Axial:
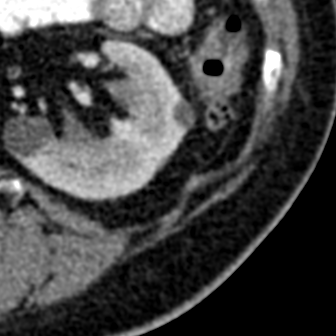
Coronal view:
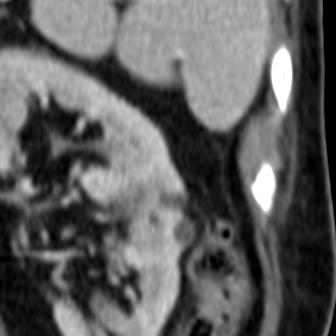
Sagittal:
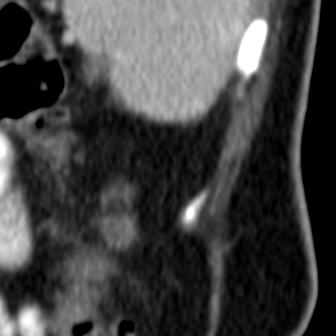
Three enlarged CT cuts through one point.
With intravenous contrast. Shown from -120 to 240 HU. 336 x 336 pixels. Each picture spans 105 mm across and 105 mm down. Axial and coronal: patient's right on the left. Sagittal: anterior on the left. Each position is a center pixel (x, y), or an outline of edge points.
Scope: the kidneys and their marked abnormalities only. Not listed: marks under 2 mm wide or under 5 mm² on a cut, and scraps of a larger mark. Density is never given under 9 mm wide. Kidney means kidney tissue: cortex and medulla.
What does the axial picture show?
Left kidney tissue: outline (113, 40) (127, 42) (141, 49) (151, 55) (166, 70) (174, 86) (178, 88) (181, 97) (181, 102) (174, 111) (174, 118) (185, 132) (183, 134) (183, 141) (179, 143) (178, 148) (168, 156) (153, 177) (139, 191) (133, 191) (119, 198) (82, 198) (44, 183) (22, 162) (26, 157) (34, 155) (55, 138) (62, 142) (96, 142) (107, 132) (107, 126) (114, 116) (118, 116) (124, 112) (125, 108) (120, 100) (120, 80) (101, 57) (101, 47); the slice crosses its mid portion.
The left kidney has an abnormality of 16 by 14 mm, medial part, at center (28, 138); about 10 HU inside, near water density, lower than the kidney tissue beside it (about 105 HU).
11 by 7 mm abnormality of the left kidney, lateral part, at center (185, 114).
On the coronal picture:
Left kidney tissue: outline (5, 49) (18, 49) (43, 54) (62, 63) (75, 72) (89, 75) (109, 92) (115, 93) (124, 101) (131, 104) (153, 124) (165, 142) (168, 157) (183, 181) (185, 191) (179, 194) (165, 194) (162, 197) (162, 200) (168, 207) (182, 208) (184, 211) (175, 229) (175, 236) (181, 246) (179, 258) (179, 294) (172, 313) (159, 335) (62, 335) (62, 331) (55, 320) (54, 314) (55, 301) (58, 298) (70, 299) (78, 309) (82, 310) (88, 316) (92, 315) (98, 300) (105, 300) (116, 309) (124, 312) (128, 311) (133, 306) (133, 301) (138, 291) (138, 282) (135, 273) (127, 267) (119, 249) (124, 235) (118, 227) (117, 218) (118, 213) (137, 211) (143, 201) (144, 196) (139, 190) (132, 194) (126, 194) (115, 201) (116, 206) (114, 211) (108, 211) (88, 196) (88, 190) (95, 176) (105, 163) (105, 158) (101, 150) (101, 137) (103, 134) (96, 123) (82, 120) (77, 112) (68, 111) (60, 103) (55, 101) (36, 104) (32, 108) (17, 147) (16, 161) (9, 169) (0, 170) (0, 52) (cut off by the picture's edge).
Abnormality of the left kidney, at center (129, 202); seen only at its margin on this cut.
Abnormality of the left kidney, lateral mid portion, 8 by 5 mm, at center (175, 200).
10 by 7 mm abnormality of the left kidney, lateral part, at center (185, 231).
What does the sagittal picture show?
On the left, this cut meets only the abnormality; it joins the kidney tissue on other slices.
Abnormality of the left kidney, 10 by 10 mm, at center (114, 231).
Abnormality of the left kidney, at center (115, 199); under 5 mm on this cut.
The abnormality at center (185, 114) (axial), center (185, 231) (coronal) and center (114, 231) (sagittal) is one and the same: left kidney, lateral part, at the junction of the lower pole and mid portion, transverse 7 mm, AP 11 mm, craniocaudal 10 mm.